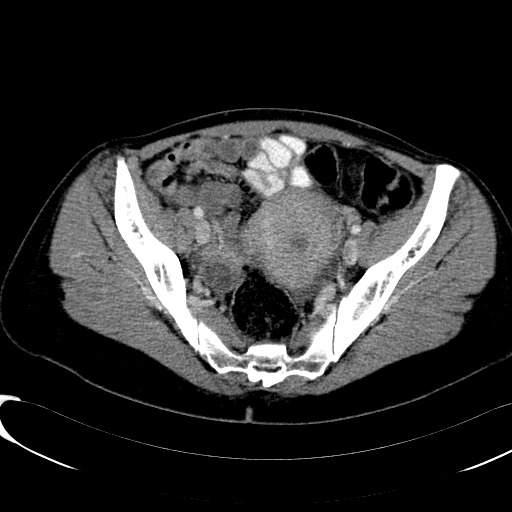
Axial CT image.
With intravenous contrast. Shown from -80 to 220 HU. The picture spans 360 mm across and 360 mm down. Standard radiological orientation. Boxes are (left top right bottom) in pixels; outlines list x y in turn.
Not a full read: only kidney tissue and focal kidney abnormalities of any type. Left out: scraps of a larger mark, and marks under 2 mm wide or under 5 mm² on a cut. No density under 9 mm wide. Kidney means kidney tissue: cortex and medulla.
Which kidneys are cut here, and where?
This slice is roughly 10 cm below the level of the kidneys and shows no kidney.
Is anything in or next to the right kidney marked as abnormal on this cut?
No.
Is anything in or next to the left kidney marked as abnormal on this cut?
No.